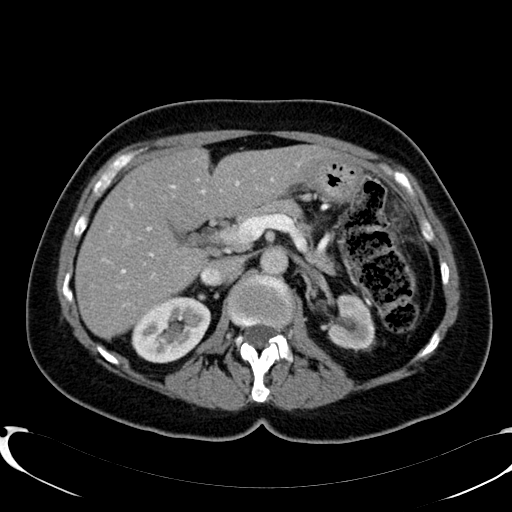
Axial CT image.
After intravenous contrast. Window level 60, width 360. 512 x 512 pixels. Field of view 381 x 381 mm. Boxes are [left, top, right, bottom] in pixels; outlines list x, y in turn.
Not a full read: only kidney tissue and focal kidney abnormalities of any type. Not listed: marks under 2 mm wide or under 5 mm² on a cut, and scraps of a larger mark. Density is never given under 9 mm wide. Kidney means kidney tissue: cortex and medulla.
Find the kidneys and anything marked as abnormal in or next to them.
Right kidney [131, 295, 213, 365], cut through its upper pole. The left renal parenchyma is at [326, 292, 377, 351]; the slice crosses its interpolar region.
No focal abnormality is marked in either kidney on this image.